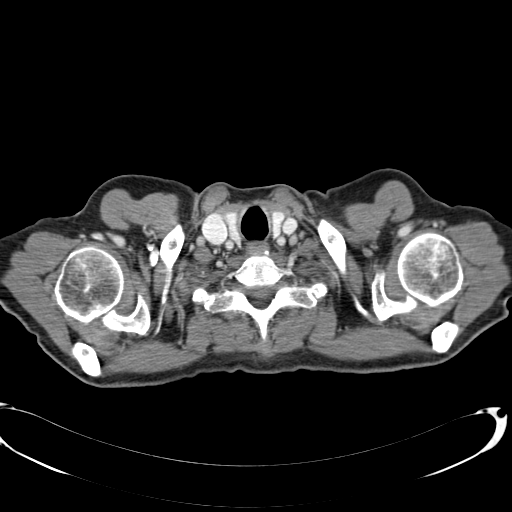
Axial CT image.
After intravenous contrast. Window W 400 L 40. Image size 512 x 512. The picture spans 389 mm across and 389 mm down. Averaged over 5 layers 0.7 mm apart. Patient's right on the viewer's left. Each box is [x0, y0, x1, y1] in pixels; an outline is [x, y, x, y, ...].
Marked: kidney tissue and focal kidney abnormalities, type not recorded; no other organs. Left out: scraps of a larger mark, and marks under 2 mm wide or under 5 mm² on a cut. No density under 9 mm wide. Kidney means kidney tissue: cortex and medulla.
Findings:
No kidney is on this slice, which lies roughly 28 cm above the level of the kidney.